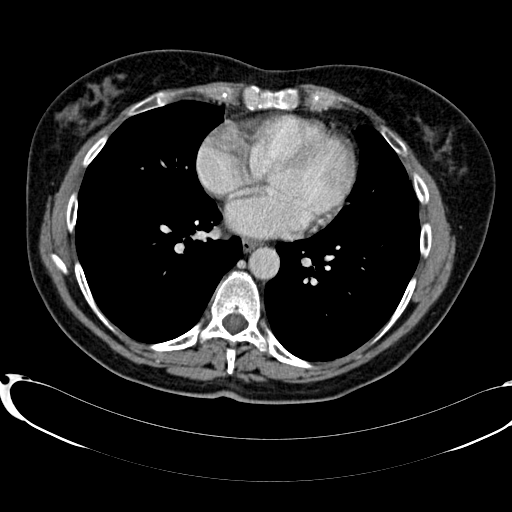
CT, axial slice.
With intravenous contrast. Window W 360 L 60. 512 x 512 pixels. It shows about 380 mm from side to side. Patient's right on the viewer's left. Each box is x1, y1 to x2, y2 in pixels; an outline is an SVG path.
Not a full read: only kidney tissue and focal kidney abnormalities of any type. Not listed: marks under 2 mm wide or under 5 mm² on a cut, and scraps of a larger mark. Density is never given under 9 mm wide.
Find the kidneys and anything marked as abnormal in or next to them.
This slice is roughly 12 cm above the level of the kidneys and shows no kidney.